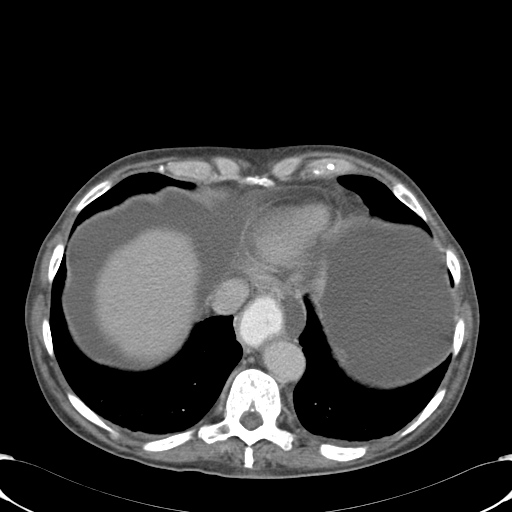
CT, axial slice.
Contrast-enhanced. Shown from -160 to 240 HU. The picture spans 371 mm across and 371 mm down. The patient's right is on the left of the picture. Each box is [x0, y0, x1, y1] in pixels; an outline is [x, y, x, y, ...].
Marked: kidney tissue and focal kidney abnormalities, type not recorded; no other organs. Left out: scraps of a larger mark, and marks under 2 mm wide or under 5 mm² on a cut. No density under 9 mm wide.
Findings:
The slice lies above the level of the kidneys, by about 9 cm; no kidney tissue is cut.